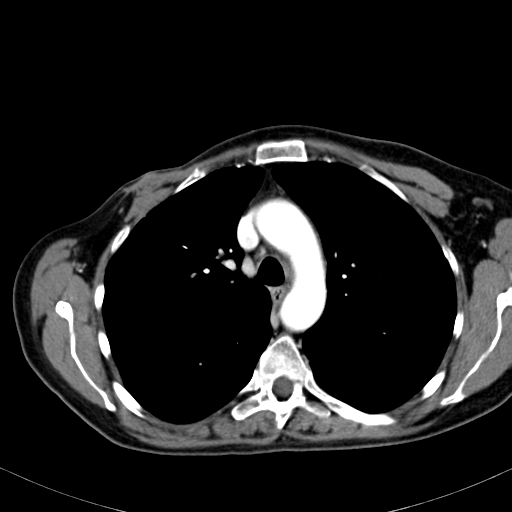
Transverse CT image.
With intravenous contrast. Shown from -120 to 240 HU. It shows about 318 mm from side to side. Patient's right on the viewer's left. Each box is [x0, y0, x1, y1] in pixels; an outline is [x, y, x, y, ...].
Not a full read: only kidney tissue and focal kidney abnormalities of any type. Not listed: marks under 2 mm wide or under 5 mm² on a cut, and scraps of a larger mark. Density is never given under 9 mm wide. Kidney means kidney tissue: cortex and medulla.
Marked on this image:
No kidney is on this slice, which lies roughly 17 cm above the level of the kidneys.